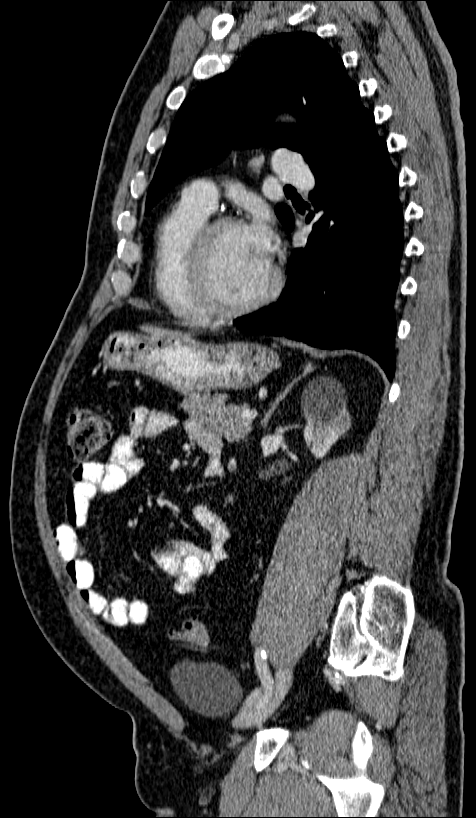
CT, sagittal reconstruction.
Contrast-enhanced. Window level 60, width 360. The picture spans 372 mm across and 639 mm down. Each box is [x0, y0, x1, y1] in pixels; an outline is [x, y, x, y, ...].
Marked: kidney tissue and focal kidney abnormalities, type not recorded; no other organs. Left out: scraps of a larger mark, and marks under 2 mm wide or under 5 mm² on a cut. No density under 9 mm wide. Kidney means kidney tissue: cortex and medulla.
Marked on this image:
Left kidney tissue: outline [305, 415, 317, 424, 330, 424, 334, 430, 334, 432, 339, 436, 338, 440, 330, 448, 328, 453, 326, 453, 322, 457, 316, 457, 310, 452, 310, 447, 313, 445, 312, 444, 311, 444, 309, 446, 306, 444].
| Finding | Site and notes | Size | Density | Location |
|---|---|---|---|---|
| lesion, left kidney | - | 50 mm | average density 10 HU, darker than the nearby kidney tissue (about 85 HU) | outline [324, 374, 328, 374, 333, 378, 340, 380, 346, 392, 343, 407, 350, 413, 351, 424, 348, 432, 346, 432, 342, 436, 334, 434, 329, 424, 316, 424, 310, 420, 305, 414, 301, 405, 302, 394, 308, 382] |
| lesion, left kidney | smaller than 5 mm in this plane | - | - | [307, 443, 314, 448] |